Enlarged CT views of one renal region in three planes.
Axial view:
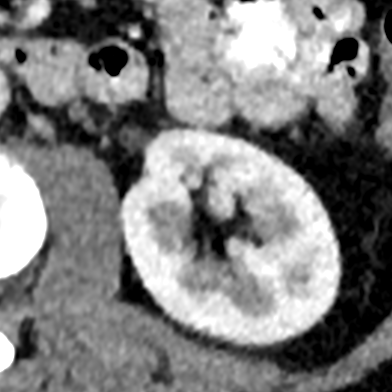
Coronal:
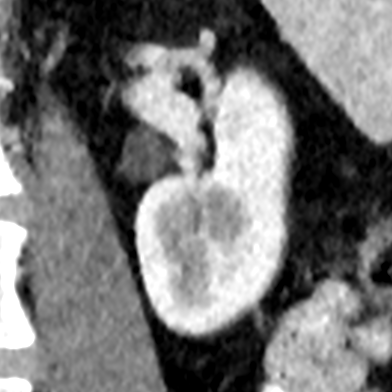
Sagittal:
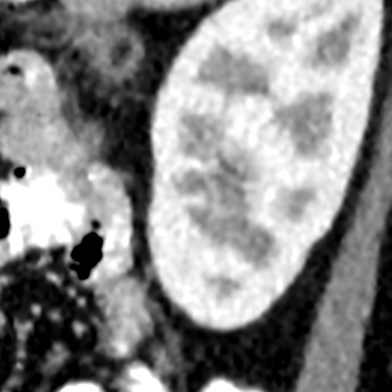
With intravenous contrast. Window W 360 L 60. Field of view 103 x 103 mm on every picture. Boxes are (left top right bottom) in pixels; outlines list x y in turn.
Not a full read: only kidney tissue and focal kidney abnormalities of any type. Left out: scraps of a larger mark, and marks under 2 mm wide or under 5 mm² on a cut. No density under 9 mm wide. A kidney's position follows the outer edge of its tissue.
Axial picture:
Left kidney tissue: (118 125 343 347).
The left kidney shows no marked focal abnormality here.
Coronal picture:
Left kidney tissue: (133 66 295 341).
The left kidney shows no marked focal abnormality here.
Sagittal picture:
Left kidney (145 0 387 334).
No focal abnormality is recorded in the left kidney on this cut.